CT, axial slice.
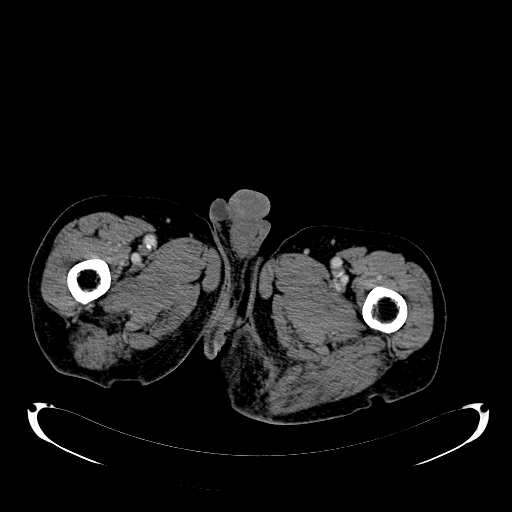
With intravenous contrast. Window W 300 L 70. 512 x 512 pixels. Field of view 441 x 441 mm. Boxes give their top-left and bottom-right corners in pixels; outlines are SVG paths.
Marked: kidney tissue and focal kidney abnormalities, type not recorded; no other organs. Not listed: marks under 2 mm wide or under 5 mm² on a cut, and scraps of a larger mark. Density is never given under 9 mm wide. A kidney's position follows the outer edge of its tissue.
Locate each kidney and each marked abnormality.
The slice lies below the level of the kidneys, by roughly 23 cm; no kidney tissue is cut.